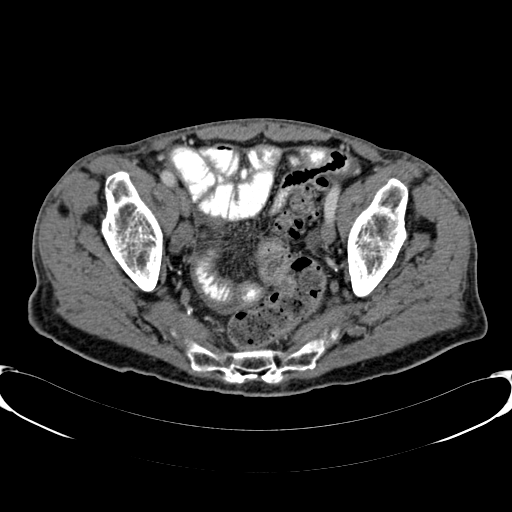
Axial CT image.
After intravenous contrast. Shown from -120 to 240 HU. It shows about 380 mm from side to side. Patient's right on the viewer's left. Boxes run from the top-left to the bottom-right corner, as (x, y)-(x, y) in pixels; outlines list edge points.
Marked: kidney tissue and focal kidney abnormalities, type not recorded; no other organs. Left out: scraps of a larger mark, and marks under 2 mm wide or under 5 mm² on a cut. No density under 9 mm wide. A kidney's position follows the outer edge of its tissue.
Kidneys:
The slice lies below the level of the kidneys, by about 15 cm; no kidney tissue is cut.